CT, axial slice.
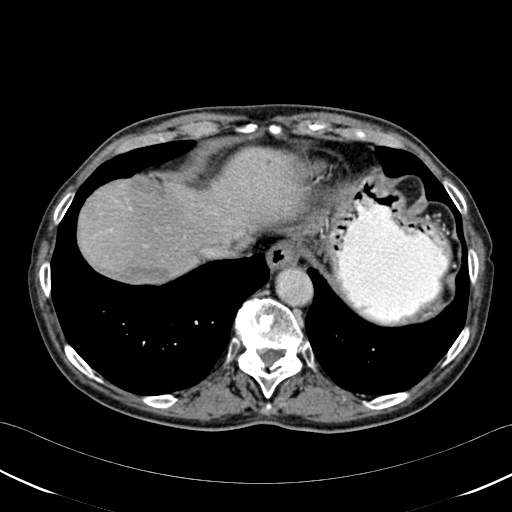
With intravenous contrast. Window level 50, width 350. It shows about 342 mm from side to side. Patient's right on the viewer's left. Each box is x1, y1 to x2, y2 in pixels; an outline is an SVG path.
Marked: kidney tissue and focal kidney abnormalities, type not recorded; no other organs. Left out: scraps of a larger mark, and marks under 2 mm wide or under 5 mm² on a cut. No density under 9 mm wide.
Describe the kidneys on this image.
No kidney is on this slice, which lies roughly 5 cm above the level of the kidneys.